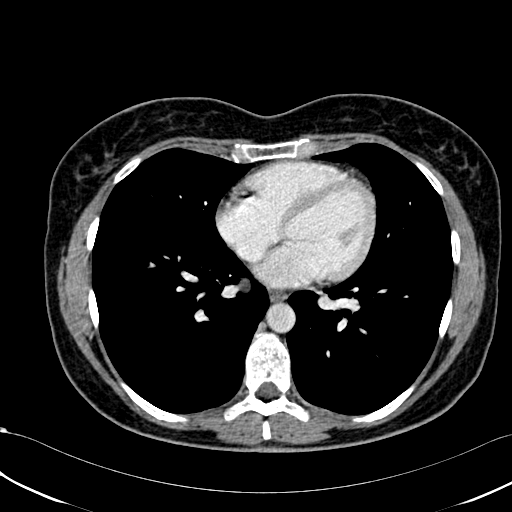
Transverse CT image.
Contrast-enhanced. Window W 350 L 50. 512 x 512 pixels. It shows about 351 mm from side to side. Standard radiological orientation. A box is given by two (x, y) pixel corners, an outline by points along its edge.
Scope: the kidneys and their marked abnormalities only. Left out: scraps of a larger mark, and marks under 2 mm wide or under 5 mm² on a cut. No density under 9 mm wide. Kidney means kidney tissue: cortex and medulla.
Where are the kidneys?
This slice is about 8 cm above the level of the kidneys and shows no kidney.
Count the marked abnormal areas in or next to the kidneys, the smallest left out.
None.